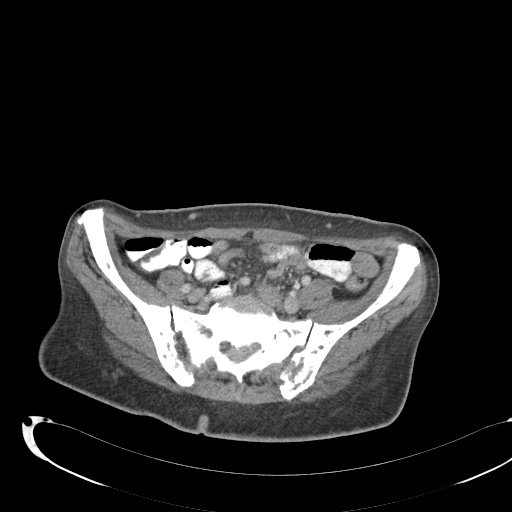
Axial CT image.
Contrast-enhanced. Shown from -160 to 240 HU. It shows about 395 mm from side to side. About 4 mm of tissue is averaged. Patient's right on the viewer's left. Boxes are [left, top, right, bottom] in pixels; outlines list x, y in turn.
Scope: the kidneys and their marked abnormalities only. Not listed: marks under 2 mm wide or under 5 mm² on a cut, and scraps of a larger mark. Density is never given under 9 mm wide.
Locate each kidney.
The slice lies below the level of the kidneys, by roughly 4 cm; no kidney tissue is cut.
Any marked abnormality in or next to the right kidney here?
No.
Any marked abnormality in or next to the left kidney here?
No.